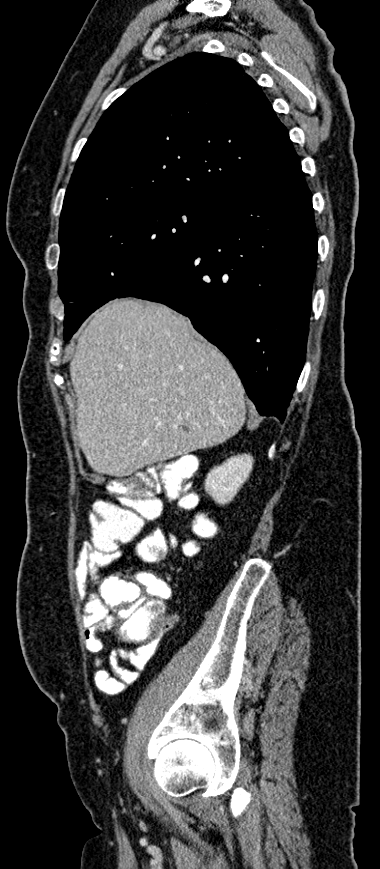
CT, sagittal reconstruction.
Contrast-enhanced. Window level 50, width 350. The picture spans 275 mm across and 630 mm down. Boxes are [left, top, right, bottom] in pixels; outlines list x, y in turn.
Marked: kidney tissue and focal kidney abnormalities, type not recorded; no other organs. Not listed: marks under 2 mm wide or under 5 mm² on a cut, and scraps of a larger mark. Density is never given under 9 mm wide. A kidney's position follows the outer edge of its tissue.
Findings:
Right kidney tissue: outline [235, 455, 251, 455, 254, 458, 254, 465, 246, 482, 242, 488, 237, 492, 233, 501, 225, 507, 220, 507, 218, 505, 215, 505, 215, 503, 204, 493, 202, 485, 206, 481, 205, 476, 212, 468, 222, 464, 227, 459].
The right kidney shows no marked focal lesion here.